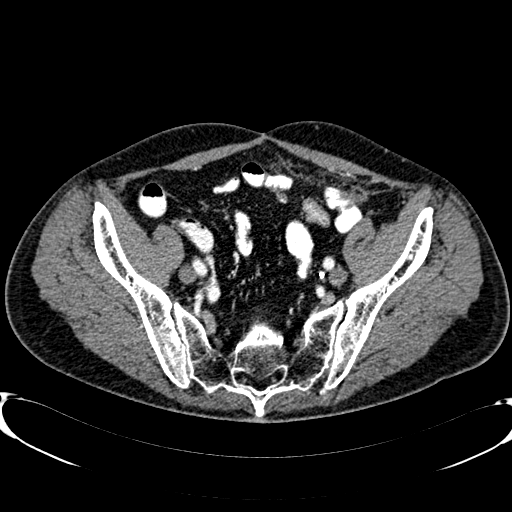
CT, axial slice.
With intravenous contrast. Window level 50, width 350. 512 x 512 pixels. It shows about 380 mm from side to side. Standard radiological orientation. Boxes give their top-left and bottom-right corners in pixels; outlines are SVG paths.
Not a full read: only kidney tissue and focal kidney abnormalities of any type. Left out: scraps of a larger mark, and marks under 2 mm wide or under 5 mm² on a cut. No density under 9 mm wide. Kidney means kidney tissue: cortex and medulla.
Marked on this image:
The slice lies below the level of the kidneys, by about 12 cm; no kidney tissue is cut.